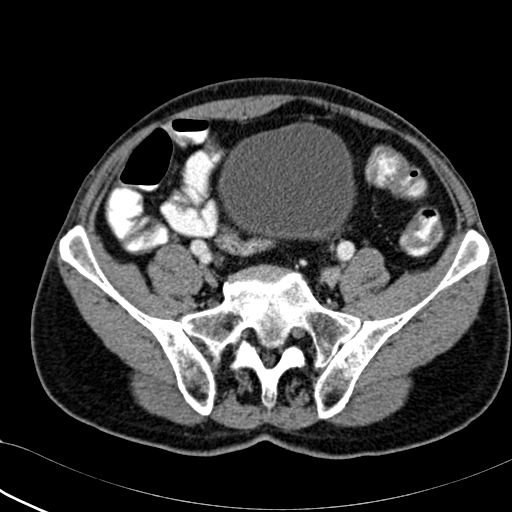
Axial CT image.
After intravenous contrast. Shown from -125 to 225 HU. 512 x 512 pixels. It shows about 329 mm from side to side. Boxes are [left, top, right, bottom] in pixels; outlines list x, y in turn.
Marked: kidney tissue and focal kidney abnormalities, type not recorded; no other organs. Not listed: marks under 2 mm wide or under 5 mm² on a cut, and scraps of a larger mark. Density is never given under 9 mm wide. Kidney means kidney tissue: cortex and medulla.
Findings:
The slice lies below the level of the kidney, by about 8 cm; no kidney tissue is cut.